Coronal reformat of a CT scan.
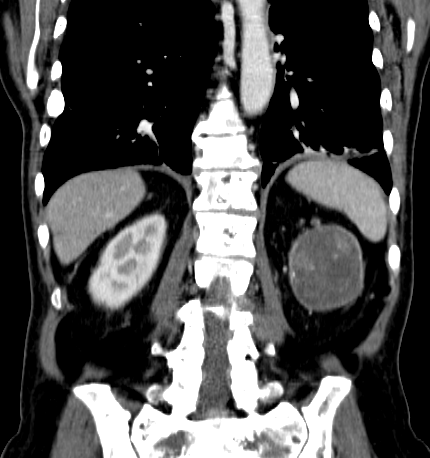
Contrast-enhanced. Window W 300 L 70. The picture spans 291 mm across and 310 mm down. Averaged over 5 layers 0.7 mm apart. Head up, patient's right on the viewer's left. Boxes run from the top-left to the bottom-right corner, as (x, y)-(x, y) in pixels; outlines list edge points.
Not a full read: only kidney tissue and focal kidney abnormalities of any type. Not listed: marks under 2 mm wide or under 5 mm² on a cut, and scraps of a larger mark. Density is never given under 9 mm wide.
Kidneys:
The right renal parenchyma is at (88, 212)-(168, 311). On the left, this cut meets only the focal abnormality; it joins the kidney tissue on other slices.
| Finding | Site and notes | Size | Density | Location |
|---|---|---|---|---|
| focal abnormality, left kidney | - | 6.1 x 5.5 cm | average density 40 HU | outline (313, 224) (335, 224) (348, 230) (356, 237) (362, 250) (361, 257) (363, 259) (364, 266) (364, 285) (361, 294) (359, 294) (353, 301) (351, 301) (347, 305) (344, 305) (334, 310) (306, 309) (304, 305) (300, 303) (294, 296) (291, 286) (292, 285) (290, 283) (290, 267) (288, 265) (289, 251) (292, 248) (292, 245) (295, 240) (305, 230) (314, 229) |
No focal abnormality is recorded in the right kidney on this cut.